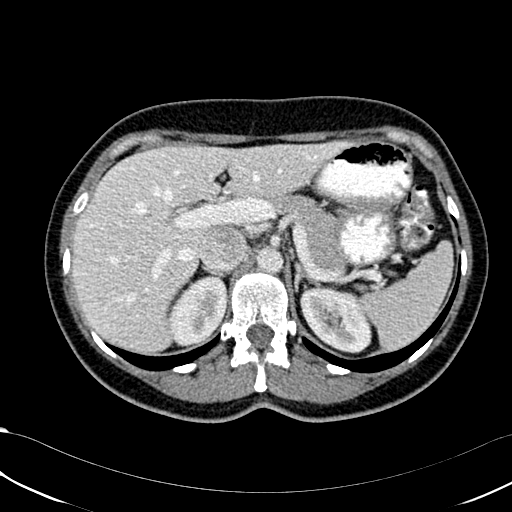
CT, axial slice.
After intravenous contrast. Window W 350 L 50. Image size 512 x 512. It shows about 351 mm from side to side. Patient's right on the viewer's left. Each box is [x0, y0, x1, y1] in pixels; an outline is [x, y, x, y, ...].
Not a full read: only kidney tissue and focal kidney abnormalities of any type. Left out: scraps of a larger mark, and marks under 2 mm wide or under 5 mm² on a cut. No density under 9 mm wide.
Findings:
The right renal parenchyma is at [168, 274, 229, 346]; the slice crosses its upper pole. The left renal parenchyma is at [299, 287, 373, 355], at the level of its upper pole.
No focal abnormality is marked in either kidney on this image.